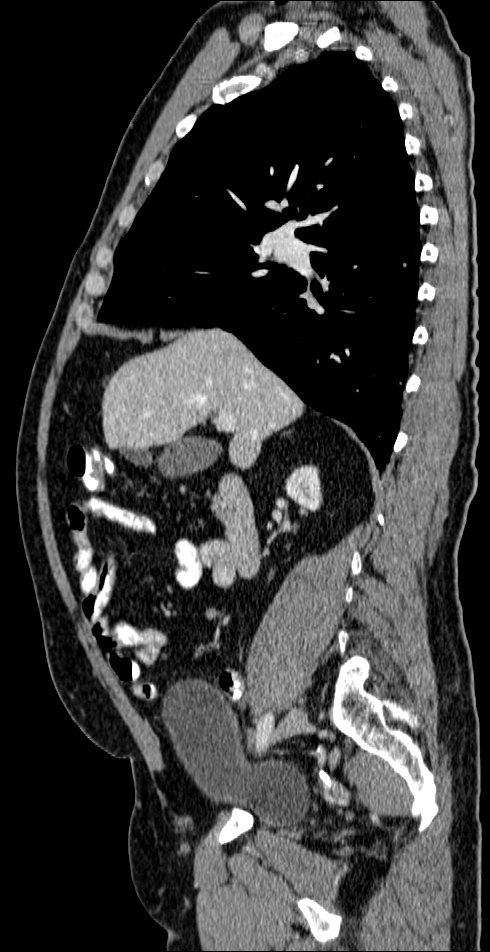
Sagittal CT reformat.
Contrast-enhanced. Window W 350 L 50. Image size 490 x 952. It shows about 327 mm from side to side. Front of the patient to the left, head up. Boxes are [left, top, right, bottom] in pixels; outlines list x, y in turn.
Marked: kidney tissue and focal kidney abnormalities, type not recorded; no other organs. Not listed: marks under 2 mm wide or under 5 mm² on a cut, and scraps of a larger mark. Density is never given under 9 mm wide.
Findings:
Right kidney tissue: outline [300, 465, 314, 465, 315, 468, 318, 470, 318, 477, 320, 479, 321, 501, 320, 505, 316, 510, 301, 510, 296, 502, 287, 494, 287, 481, 294, 470].
The right kidney shows no marked focal lesion here.